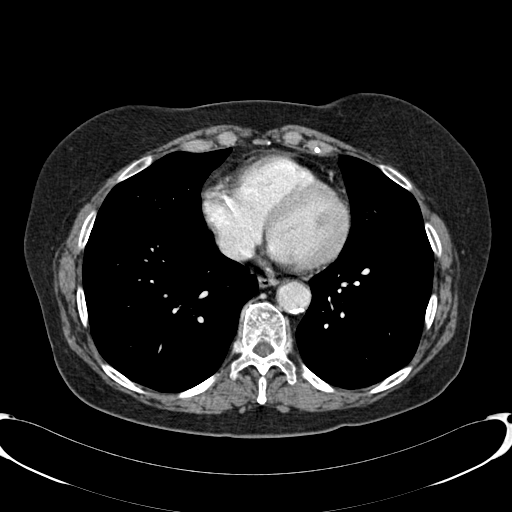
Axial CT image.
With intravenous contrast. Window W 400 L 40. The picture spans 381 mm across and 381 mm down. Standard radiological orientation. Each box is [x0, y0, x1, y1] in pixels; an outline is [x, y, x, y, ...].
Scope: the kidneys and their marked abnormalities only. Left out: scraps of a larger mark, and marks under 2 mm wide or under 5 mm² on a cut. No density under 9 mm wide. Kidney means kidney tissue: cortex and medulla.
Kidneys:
The slice lies above the level of the kidney, by about 7 cm; no kidney tissue is cut.